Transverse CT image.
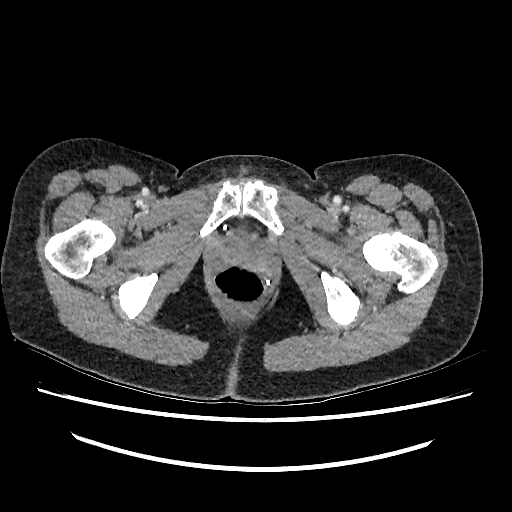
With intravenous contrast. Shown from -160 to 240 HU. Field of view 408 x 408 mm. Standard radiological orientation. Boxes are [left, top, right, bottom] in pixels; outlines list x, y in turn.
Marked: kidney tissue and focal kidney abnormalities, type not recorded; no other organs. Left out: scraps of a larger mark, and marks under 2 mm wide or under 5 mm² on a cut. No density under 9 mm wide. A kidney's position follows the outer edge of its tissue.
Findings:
The slice lies below the level of the kidneys, by roughly 22 cm; no kidney tissue is cut.